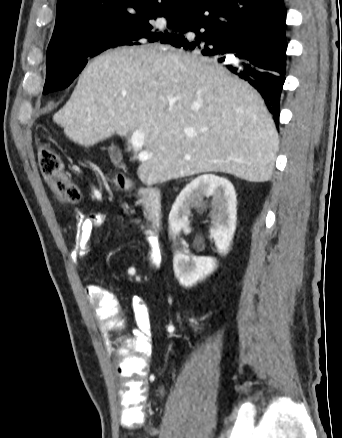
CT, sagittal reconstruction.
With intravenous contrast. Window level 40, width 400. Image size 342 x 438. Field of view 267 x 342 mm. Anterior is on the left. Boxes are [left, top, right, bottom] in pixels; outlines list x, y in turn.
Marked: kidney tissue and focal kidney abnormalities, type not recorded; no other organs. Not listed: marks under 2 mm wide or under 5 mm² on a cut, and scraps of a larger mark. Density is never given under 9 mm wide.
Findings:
Right kidney tissue: outline [206, 173, 213, 173, 222, 176, 228, 179, 234, 186, 237, 201, 236, 228, 232, 240, 232, 245, 228, 253, 219, 254, 209, 232, 212, 216, 212, 199, 207, 198, 206, 199, 208, 201, 205, 205, 199, 205, 192, 210, 191, 223, 180, 233, 182, 235, 179, 240, 180, 247, 187, 255, 210, 257, 215, 260, 216, 263, 215, 269, 206, 274, 195, 285, 184, 286, 179, 281, 174, 270, 174, 254, 173, 249, 171, 247, 173, 241, 169, 236, 168, 216, 175, 199, 179, 195, 183, 187, 193, 179].
No focal abnormality is marked in the right kidney on this image.